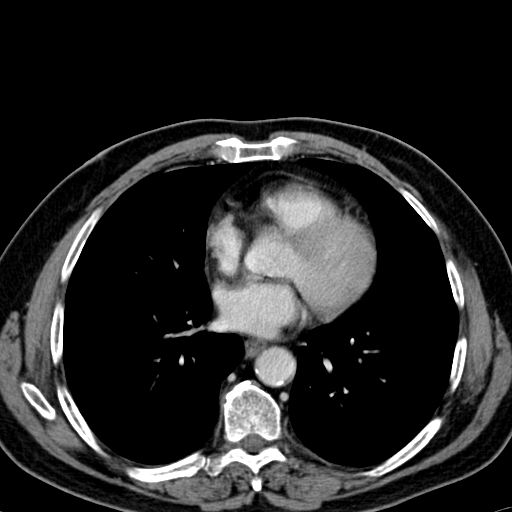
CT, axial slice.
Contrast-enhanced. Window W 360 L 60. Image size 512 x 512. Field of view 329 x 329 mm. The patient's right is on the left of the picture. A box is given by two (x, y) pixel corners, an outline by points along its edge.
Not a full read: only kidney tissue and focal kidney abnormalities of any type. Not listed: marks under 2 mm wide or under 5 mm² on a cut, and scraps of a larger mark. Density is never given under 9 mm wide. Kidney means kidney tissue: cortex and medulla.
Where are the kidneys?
This slice is about 9 cm above the level of the kidneys and shows no kidney.
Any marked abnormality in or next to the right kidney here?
No.
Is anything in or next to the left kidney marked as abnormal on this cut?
No.